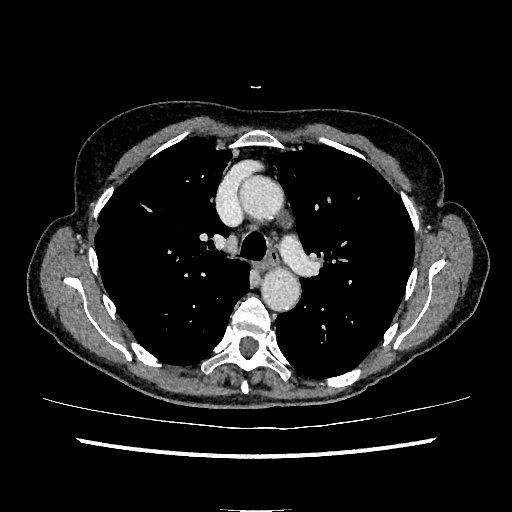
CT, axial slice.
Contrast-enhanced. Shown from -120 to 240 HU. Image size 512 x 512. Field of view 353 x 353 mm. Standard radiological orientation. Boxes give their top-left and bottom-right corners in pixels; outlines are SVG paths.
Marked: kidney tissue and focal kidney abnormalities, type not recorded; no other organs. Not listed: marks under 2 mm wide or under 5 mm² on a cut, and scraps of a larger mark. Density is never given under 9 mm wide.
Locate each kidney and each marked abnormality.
No kidney is on this slice, which lies roughly 17 cm above the level of the kidneys.